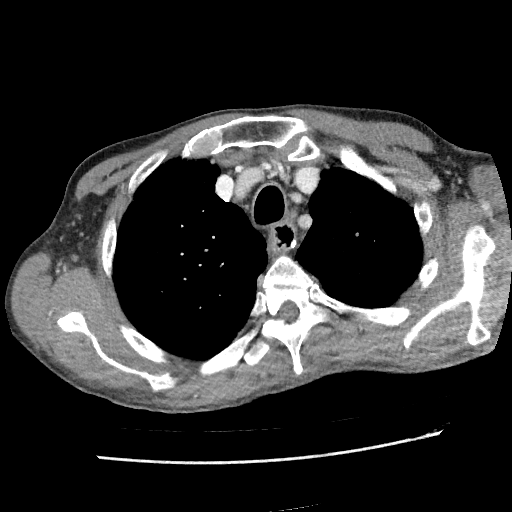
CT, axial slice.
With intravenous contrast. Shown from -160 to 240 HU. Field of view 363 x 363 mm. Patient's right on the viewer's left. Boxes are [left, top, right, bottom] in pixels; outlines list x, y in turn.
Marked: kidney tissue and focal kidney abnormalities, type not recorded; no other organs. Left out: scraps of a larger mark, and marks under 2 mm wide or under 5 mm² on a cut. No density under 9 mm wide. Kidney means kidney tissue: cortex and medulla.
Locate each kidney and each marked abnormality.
This slice is about 18 cm above the level of the kidneys and shows no kidney.